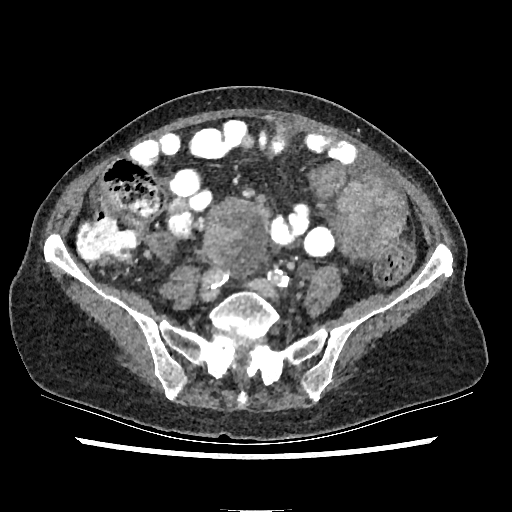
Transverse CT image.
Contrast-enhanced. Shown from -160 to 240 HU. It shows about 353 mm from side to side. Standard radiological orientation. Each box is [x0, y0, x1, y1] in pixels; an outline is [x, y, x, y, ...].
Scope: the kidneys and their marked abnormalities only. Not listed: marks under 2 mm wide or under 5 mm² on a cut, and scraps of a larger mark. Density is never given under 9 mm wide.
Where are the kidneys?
The slice lies below the level of the kidneys, by about 5 cm; no kidney tissue is cut.
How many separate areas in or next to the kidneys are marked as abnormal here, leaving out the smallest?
None.